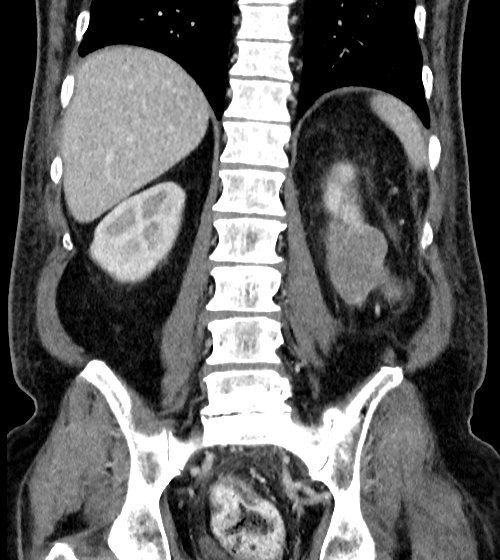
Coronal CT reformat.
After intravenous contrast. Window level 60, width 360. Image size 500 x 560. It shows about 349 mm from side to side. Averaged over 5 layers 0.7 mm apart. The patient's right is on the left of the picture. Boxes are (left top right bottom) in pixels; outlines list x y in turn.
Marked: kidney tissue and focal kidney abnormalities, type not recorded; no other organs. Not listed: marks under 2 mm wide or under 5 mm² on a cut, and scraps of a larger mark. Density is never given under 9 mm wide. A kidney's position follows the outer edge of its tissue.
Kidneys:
Right kidney tissue: (88 178 187 284). Left kidney tissue: (322 158 367 229).
- 7.0 x 5.2 cm focal abnormality of the left kidney, outline (340 225 352 227 373 227 384 236 388 244 386 247 387 256 384 262 384 267 402 285 404 295 401 299 388 299 381 289 376 289 366 298 365 301 361 303 351 304 347 303 344 300 340 295 332 276 330 246 328 240 328 228); mean about 70 HU, lower than the kidney tissue beside it (about 100 HU).
The right kidney shows no marked focal abnormality here.